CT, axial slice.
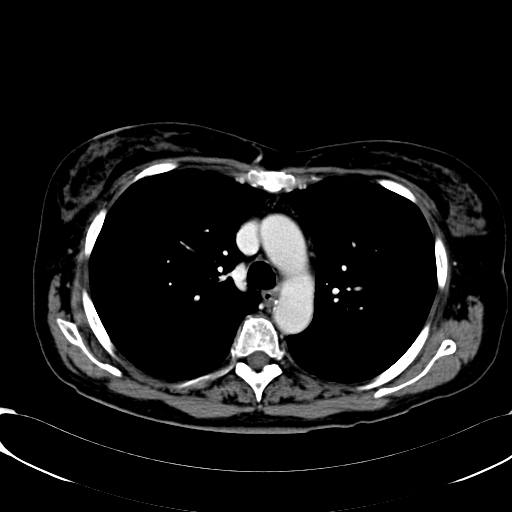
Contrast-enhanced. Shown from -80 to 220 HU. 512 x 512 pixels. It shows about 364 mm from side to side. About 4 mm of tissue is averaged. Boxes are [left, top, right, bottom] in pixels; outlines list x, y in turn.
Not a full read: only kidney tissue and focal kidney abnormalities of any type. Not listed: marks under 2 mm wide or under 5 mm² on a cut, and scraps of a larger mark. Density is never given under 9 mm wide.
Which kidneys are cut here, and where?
The slice lies above the level of the kidneys, by roughly 20 cm; no kidney tissue is cut.
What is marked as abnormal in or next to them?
None.